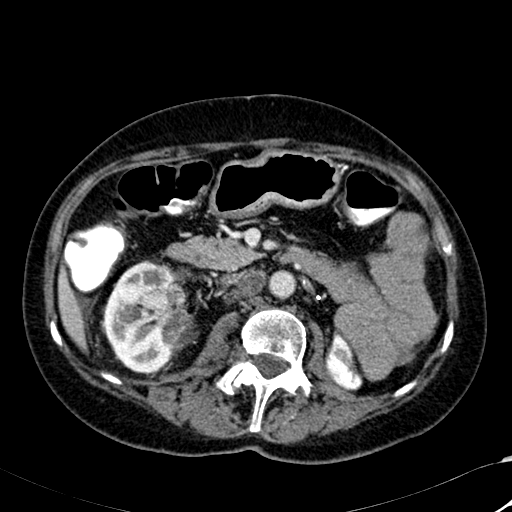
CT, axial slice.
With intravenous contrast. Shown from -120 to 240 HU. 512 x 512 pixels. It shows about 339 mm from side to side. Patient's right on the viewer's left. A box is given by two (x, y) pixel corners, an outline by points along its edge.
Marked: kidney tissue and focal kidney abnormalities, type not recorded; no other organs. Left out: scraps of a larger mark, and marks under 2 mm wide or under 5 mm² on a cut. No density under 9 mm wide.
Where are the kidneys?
Right kidney tissue: outline (144, 263) (152, 263) (155, 265) (166, 267) (170, 272) (176, 272) (179, 270) (184, 270) (187, 272) (188, 279) (184, 282) (176, 282) (173, 284) (169, 291) (172, 294) (185, 294) (184, 303) (177, 304) (177, 306) (174, 306) (182, 307) (188, 315) (183, 320) (183, 321) (187, 325) (193, 322) (195, 327) (195, 341) (193, 339) (188, 345) (184, 346) (172, 355) (161, 367) (151, 372) (136, 371) (127, 366) (121, 360) (108, 340) (104, 323) (107, 305) (118, 281) (128, 270) (139, 264), at the level of its middle third. The left renal fossa holds no kidney.
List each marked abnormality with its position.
Lesion of the right kidney, medial part, 6 x 5 mm, at (182, 314)-(193, 326).